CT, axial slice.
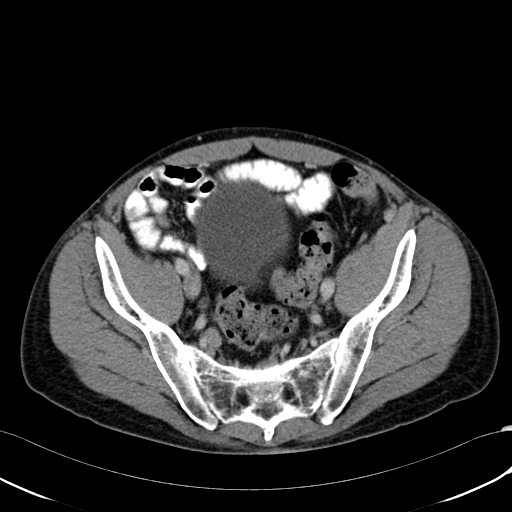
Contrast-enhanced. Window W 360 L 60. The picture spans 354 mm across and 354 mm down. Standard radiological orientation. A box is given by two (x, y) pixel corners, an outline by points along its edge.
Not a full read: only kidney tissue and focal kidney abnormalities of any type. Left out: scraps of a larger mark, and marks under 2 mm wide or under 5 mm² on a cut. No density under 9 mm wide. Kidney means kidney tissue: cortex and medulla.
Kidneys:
This slice is roughly 10 cm below the level of the kidneys and shows no kidney.